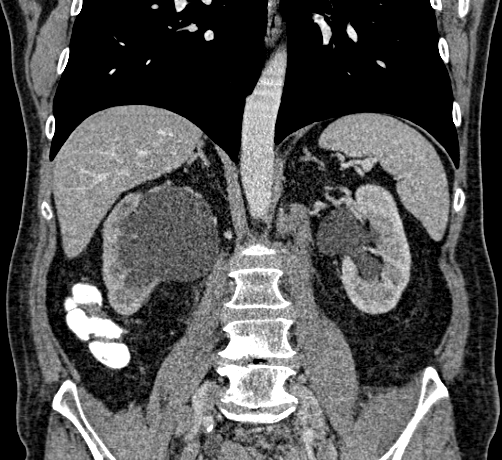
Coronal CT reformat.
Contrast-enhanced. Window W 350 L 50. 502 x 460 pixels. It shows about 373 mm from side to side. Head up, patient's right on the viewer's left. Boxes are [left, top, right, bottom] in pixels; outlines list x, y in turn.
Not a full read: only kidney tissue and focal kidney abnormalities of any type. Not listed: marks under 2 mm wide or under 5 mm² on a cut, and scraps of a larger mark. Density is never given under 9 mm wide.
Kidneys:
Right kidney tissue: outline [133, 193, 137, 193, 141, 196, 136, 210, 127, 218, 121, 228, 118, 243, 118, 257, 122, 262, 124, 269, 129, 278, 127, 281, 127, 284, 131, 288, 137, 288, 150, 283, 155, 283, 156, 286, 150, 292, 144, 304, 136, 312, 130, 315, 121, 315, 115, 311, 113, 304, 110, 302, 109, 290, 102, 277, 103, 229, 107, 217, 110, 215, 116, 205, 125, 196]. Left kidney tissue: outline [363, 185, 381, 186, 388, 191, 393, 197, 393, 199, 396, 202, 402, 224, 404, 226, 405, 235, 408, 240, 410, 249, 410, 259, 412, 261, 410, 265, 409, 282, 405, 290, 401, 294, 400, 300, 391, 311, 385, 312, 383, 314, 366, 314, 360, 311, 351, 302, 343, 287, 342, 282, 342, 265, 343, 259, 346, 256, 356, 264, 358, 267, 359, 275, 363, 279, 379, 280, 381, 278, 383, 261, 379, 254, 379, 236, 371, 226, 370, 221, 363, 219, 356, 210, 356, 191].
No focal abnormality is marked in the left kidney on this image.